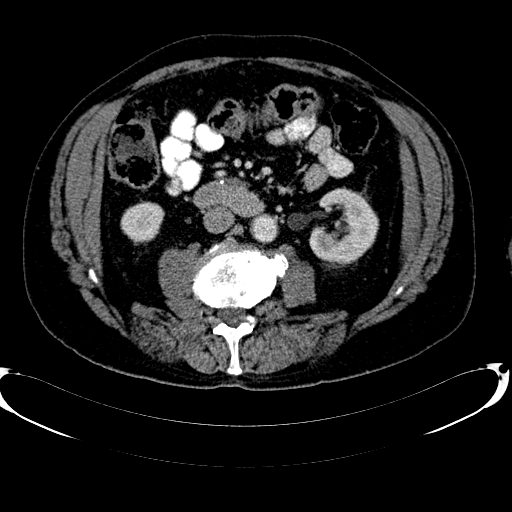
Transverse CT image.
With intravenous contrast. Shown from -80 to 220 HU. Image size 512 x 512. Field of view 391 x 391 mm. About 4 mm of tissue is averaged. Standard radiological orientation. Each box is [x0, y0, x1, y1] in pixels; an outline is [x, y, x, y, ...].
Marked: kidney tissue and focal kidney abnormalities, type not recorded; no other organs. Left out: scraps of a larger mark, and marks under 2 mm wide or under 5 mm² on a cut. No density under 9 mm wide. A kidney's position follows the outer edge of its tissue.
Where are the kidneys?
The right renal parenchyma is at [120, 200, 166, 244], cut through its lower pole. Left kidney tissue: outline [335, 189, 347, 189, 356, 192, 371, 206, 378, 220, 378, 230, 376, 238, 371, 247, 355, 262, 348, 263, 345, 265, 346, 266, 324, 265, 324, 263, 321, 262, 322, 260, 313, 253, 312, 248, 309, 244, 309, 238, 310, 234, 312, 233, 312, 230, 316, 227, 322, 228, 324, 230, 323, 233, 316, 235, 314, 238, 316, 247, 324, 254, 330, 254, 334, 251, 336, 242, 338, 240, 341, 240, 348, 233, 346, 211, 344, 209, 341, 206, 338, 206, 337, 204, 336, 204, 335, 206, 320, 206, 320, 200, 322, 196, 324, 196, 327, 192].
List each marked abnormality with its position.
- Focal abnormality of the left kidney, posteromedial part, 19 mm, at [313, 231, 337, 255]; about 85 HU inside, hypodense to the adjacent parenchyma (115 HU).
The right kidney shows no marked focal abnormality here.